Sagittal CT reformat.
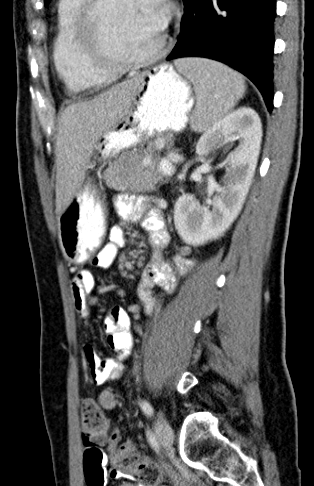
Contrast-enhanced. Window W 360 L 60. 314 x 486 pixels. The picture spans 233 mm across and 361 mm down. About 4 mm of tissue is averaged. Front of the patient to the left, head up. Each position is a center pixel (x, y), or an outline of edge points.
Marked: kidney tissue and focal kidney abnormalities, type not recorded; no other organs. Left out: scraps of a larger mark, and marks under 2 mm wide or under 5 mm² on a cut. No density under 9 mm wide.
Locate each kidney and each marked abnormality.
Left kidney tissue: outline (241, 107) (249, 107) (255, 110) (260, 117) (262, 126) (260, 154) (245, 203) (238, 217) (222, 236) (200, 245) (187, 244) (182, 240) (175, 226) (174, 207) (177, 198) (184, 194) (193, 194) (205, 208) (209, 209) (213, 204) (215, 194) (219, 190) (221, 185) (222, 177) (226, 171) (227, 161) (237, 148) (239, 141) (235, 137) (225, 138) (220, 148) (205, 157) (199, 157) (197, 155) (196, 145) (199, 139) (217, 121) (227, 117) (231, 112).
The left kidney shows no marked focal abnormality here.